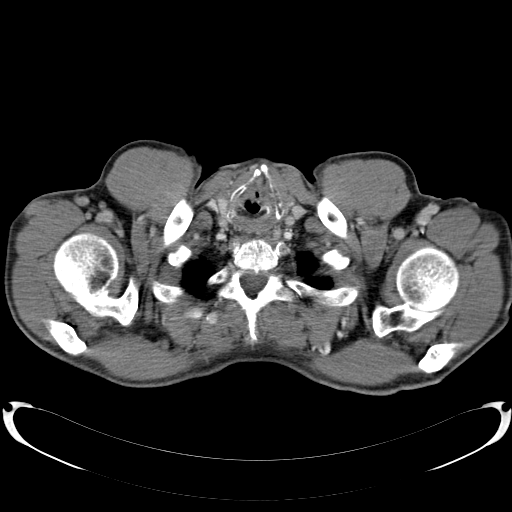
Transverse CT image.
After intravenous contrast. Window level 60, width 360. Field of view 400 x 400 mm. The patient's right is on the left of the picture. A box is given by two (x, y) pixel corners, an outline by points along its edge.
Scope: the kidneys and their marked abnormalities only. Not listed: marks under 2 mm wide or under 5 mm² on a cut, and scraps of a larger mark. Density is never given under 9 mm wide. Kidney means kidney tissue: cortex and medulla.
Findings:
This slice is about 22 cm above the level of the kidneys and shows no kidney.